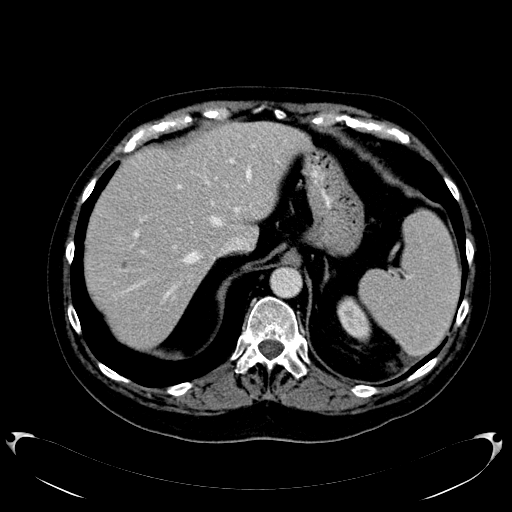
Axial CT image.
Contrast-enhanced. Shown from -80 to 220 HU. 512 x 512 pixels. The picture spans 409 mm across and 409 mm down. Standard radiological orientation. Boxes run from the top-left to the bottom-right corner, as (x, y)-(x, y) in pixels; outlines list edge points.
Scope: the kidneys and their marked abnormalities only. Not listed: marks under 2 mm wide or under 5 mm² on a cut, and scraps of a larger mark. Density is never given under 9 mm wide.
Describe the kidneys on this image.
No right kidney on this image. Left kidney tissue: outline (344, 298) (352, 298) (356, 300) (359, 306) (362, 308) (364, 313) (366, 314) (369, 322) (369, 327) (371, 328) (371, 332) (369, 333) (369, 337) (367, 340) (359, 340) (352, 337) (350, 334) (347, 333) (347, 331) (343, 328) (342, 324) (340, 323) (338, 317) (338, 304).
No focal abnormality is marked in the left kidney on this image.